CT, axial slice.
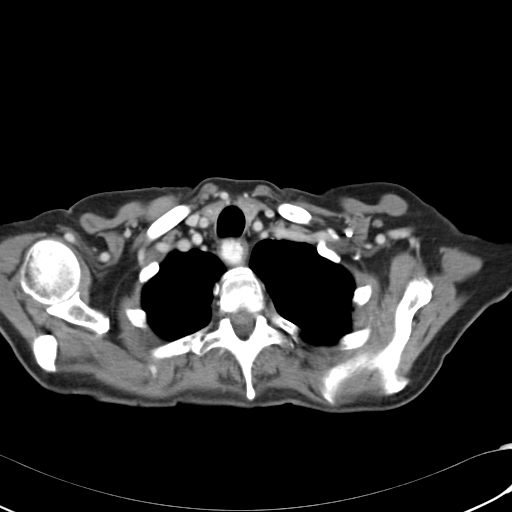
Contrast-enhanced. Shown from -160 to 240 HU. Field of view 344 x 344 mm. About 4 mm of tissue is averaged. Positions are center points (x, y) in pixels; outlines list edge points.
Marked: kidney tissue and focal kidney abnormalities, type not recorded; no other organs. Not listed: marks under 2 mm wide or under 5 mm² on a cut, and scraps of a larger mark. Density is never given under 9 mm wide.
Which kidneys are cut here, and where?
The slice lies above the level of the kidneys, by about 22 cm; no kidney tissue is cut.
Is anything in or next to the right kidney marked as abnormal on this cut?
No.
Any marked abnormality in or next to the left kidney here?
No.